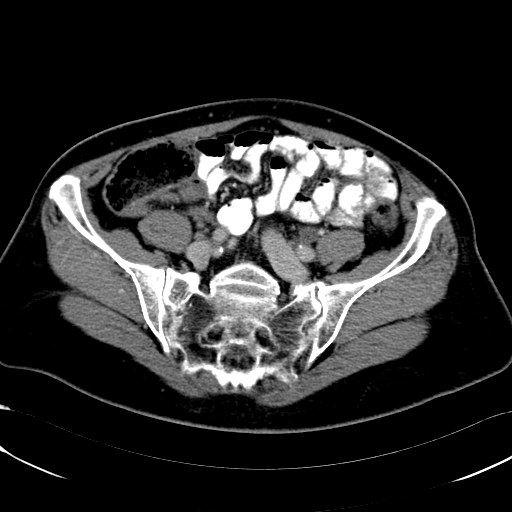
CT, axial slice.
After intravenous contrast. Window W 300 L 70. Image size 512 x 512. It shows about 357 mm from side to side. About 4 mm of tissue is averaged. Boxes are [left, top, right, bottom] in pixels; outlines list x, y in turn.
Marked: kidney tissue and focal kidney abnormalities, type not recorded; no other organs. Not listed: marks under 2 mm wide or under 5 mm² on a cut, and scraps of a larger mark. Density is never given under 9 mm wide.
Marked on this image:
The slice lies below the level of the kidneys, by about 4 cm; no kidney tissue is cut.